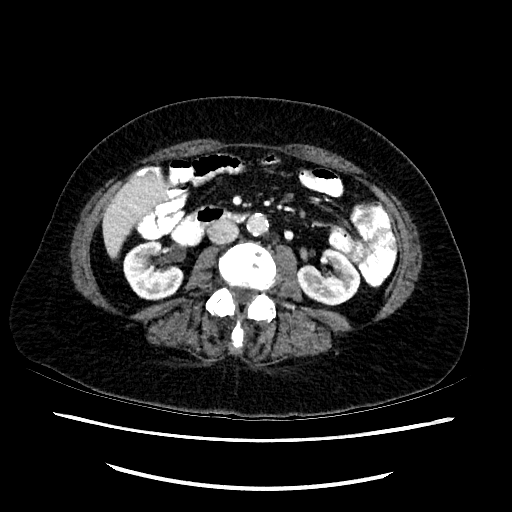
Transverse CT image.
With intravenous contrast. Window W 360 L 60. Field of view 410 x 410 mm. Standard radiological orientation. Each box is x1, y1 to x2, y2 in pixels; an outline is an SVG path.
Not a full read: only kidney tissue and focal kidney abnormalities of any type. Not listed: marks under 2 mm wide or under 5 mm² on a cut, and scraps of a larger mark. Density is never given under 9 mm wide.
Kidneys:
The right renal parenchyma is at x1=121 y1=240 x2=186 y2=302, cut through its interpolar region. Left kidney x1=296 y1=247 x2=362 y2=307.
No focal abnormality is marked in either kidney on this image.